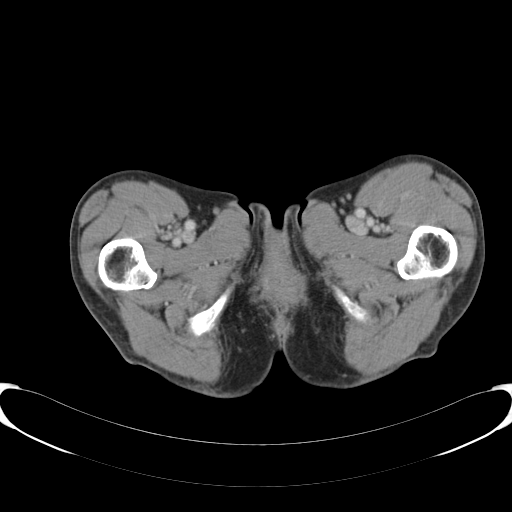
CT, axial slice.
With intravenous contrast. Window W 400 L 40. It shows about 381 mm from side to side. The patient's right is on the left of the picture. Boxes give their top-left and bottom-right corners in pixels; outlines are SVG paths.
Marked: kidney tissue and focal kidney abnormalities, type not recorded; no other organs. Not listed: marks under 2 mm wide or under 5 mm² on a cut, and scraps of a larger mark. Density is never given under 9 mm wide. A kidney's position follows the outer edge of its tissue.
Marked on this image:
This slice is about 19 cm below the level of the kidneys and shows no kidney.